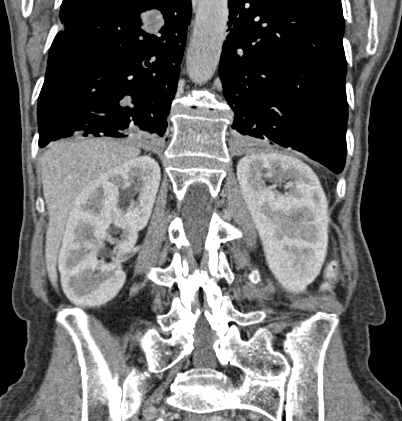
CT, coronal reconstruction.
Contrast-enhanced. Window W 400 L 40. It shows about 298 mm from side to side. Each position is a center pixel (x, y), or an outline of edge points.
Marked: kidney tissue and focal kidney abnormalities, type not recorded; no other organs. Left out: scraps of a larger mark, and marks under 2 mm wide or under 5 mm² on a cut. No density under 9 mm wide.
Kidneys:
Right kidney tissue: outline (138, 157) (149, 157) (154, 159) (161, 169) (161, 179) (159, 183) (159, 189) (152, 206) (150, 218) (147, 220) (146, 225) (141, 234) (135, 240) (133, 247) (126, 252) (122, 259) (121, 268) (124, 270) (125, 273) (124, 284) (116, 297) (108, 303) (101, 306) (78, 306) (71, 302) (66, 296) (62, 286) (62, 278) (58, 270) (59, 255) (62, 250) (62, 245) (68, 221) (75, 200) (91, 181) (95, 180) (110, 169). Left kidney tissue: outline (274, 153) (290, 156) (303, 162) (310, 167) (319, 180) (326, 196) (327, 207) (329, 209) (329, 245) (327, 248) (325, 263) (315, 281) (308, 287) (303, 294) (300, 295) (291, 295) (285, 293) (276, 282) (268, 267) (263, 250) (263, 245) (257, 234) (256, 228) (245, 203) (244, 193) (242, 190) (237, 170) (237, 165) (245, 155) (261, 155).
No focal abnormality is marked in the left kidney on this image.